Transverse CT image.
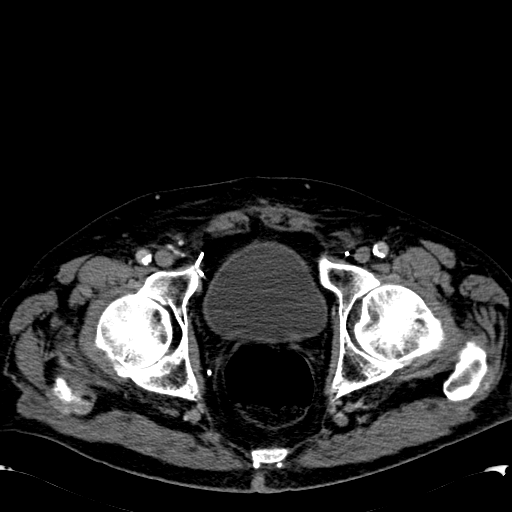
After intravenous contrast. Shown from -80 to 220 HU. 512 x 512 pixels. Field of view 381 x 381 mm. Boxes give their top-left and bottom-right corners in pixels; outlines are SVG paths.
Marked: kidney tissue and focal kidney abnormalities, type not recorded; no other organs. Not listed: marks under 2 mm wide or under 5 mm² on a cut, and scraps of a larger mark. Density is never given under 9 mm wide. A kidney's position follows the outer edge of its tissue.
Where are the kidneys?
The slice lies below the level of the kidneys, by about 18 cm; no kidney tissue is cut.
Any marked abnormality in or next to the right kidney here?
No.
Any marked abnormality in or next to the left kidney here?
No.